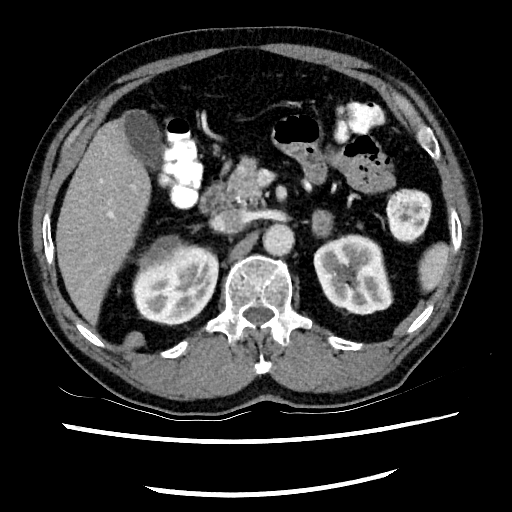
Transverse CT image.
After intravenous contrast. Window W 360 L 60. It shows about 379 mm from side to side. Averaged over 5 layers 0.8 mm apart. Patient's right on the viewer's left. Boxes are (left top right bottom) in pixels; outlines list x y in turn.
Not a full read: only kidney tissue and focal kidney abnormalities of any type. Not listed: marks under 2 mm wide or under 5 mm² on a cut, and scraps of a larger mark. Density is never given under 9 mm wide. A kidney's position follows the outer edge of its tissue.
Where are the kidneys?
Right kidney tissue: outline (190 247 200 248 209 252 218 263 218 276 216 279 215 288 208 303 195 317 183 323 175 324 172 326 145 318 139 311 135 299 134 286 137 277 154 264). The left renal parenchyma is at (312 233 394 317); the slice crosses its upper pole.
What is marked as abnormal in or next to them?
- 34 mm mass next to the right kidney, outline (164 236 171 236 180 239 181 245 179 250 176 253 161 261 156 262 147 267 142 266 141 262 147 255 157 239); probably arising from the adrenal gland; mean about 40 HU, lower than the kidney tissue beside it (about 155 HU).
No lesion is recorded in the left kidney on this cut.